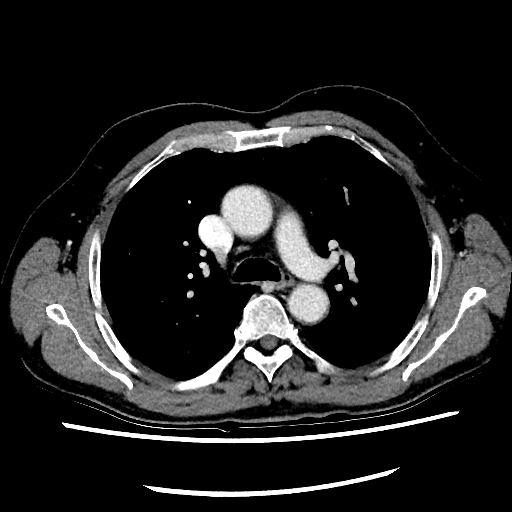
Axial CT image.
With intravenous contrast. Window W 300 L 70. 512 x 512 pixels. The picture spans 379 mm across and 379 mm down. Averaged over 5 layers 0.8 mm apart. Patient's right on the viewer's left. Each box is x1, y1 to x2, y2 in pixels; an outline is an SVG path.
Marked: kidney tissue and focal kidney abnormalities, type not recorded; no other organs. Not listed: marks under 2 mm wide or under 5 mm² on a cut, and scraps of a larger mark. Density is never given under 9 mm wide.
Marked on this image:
No kidney is on this slice, which lies roughly 19 cm above the level of the kidneys.